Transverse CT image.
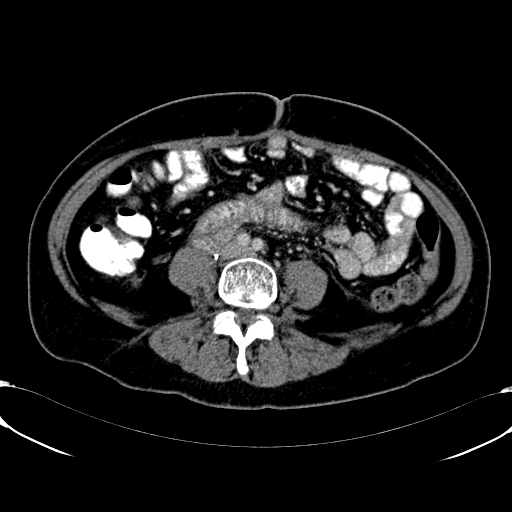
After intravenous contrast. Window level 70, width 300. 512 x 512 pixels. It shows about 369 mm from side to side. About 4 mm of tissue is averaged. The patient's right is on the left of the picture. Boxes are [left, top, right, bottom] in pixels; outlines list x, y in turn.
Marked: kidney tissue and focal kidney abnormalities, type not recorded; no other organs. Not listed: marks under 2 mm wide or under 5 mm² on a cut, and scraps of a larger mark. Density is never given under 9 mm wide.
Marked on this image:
No kidney is on this slice, which lies roughly 3 cm below the level of the kidneys.